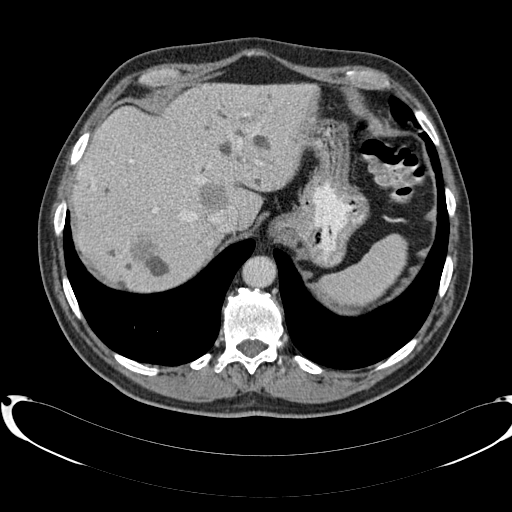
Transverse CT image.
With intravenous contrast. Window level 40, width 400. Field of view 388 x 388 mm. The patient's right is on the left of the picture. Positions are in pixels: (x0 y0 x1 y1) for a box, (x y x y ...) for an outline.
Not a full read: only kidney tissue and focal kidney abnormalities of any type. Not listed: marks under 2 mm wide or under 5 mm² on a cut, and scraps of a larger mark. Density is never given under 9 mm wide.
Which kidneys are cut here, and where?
The slice lies above the level of the kidneys, by about 5 cm; no kidney tissue is cut.
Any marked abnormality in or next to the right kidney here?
No.
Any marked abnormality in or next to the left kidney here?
No.